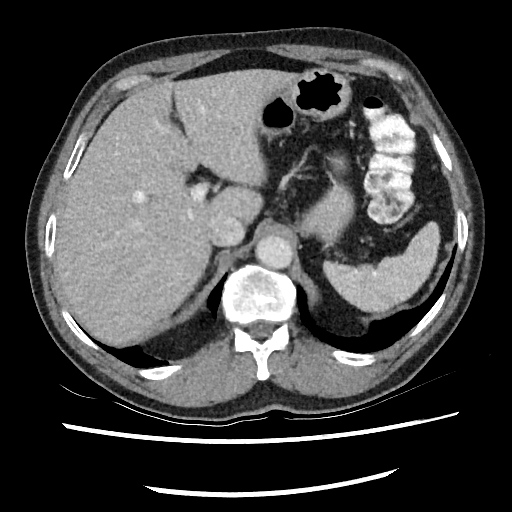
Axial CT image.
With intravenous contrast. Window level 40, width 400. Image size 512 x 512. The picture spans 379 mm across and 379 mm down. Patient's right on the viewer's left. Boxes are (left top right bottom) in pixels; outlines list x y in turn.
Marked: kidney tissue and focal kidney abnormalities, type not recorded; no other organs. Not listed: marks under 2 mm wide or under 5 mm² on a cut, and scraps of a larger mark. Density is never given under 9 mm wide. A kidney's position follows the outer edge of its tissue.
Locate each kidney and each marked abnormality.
No kidney is on this slice, which lies less than 3 cm above the level of the kidneys.